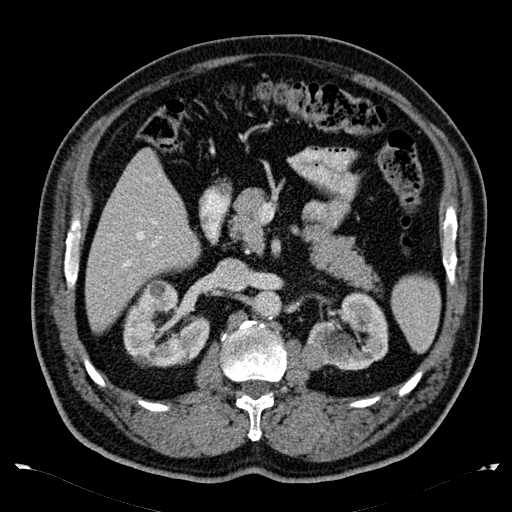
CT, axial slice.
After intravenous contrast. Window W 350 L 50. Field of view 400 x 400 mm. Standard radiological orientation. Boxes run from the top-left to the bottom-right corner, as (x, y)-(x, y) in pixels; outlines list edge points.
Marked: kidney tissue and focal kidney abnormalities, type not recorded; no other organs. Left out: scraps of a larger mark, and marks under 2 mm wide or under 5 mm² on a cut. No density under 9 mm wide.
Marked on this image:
Right kidney tissue: outline (166, 284) (174, 288) (178, 297) (177, 302) (172, 309) (159, 312) (154, 317) (153, 321) (155, 324) (155, 330) (152, 337) (155, 343) (158, 345) (169, 339) (178, 337) (187, 326) (197, 318) (203, 318) (206, 320) (209, 325) (209, 335) (205, 345) (194, 358) (189, 359) (190, 354) (188, 352) (182, 359) (182, 363) (168, 366) (150, 365) (150, 361) (145, 355) (138, 355) (133, 359) (129, 353) (124, 341) (125, 321) (131, 308) (133, 306) (139, 306) (141, 304) (139, 300) (140, 296) (149, 286) (150, 293) (154, 297) (160, 298) (166, 291); the slice crosses its mid portion. Left kidney tissue: outline (353, 293) (360, 293) (368, 296) (378, 306) (385, 319) (388, 329) (388, 352) (382, 358) (377, 360) (368, 367) (358, 370) (346, 370) (332, 365) (324, 364) (325, 358) (323, 352) (314, 344) (308, 343) (308, 340) (312, 329) (317, 324) (333, 321) (339, 330) (337, 329) (337, 333) (330, 335) (325, 341) (325, 345) (330, 359) (333, 359) (342, 351) (348, 348) (350, 345) (359, 348) (363, 344) (366, 337) (366, 334) (357, 328) (347, 325) (341, 320) (341, 309) (343, 303) (346, 298).
1.2 x 0.9 cm abnormality of the right kidney, posterolateral part, at (134, 353)-(151, 367); mean about 25 HU, lower than the kidney tissue beside it (about 110 HU).
Right renal abnormality, at (134, 299)-(142, 307); smaller than 5 mm in this plane.
Abnormality of the right kidney, 0.6 x 0.6 cm, at (148, 349)-(158, 359).
1.4 x 1.3 cm abnormality of the right kidney, anterior part, at (148, 281)-(168, 299); about 25 HU inside, hypodense to the adjacent parenchyma (110 HU).
0.8 x 0.4 cm abnormality of the right kidney, posteromedial part, at (181, 351)-(191, 363).
The left kidney has an abnormality of 2.2 x 1.8 cm, at (301, 342)-(326, 371); average density 65 HU, similar to the adjacent parenchyma (75 HU).
2.3 x 1.8 cm abnormality of the left kidney, posteromedial part, at (324, 332)-(353, 360); mean about 15 HU, darker than the nearby kidney tissue (about 60 HU).